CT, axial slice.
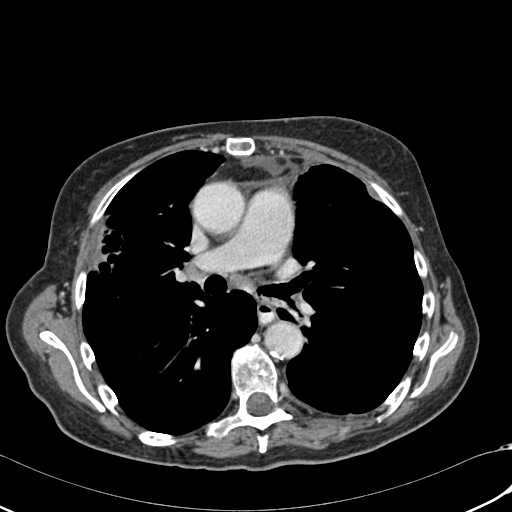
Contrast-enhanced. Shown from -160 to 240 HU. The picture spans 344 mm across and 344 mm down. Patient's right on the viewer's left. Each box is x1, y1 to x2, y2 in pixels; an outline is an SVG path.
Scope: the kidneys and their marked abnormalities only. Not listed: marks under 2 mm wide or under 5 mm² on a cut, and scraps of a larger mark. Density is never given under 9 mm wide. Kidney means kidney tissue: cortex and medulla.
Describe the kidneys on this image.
No kidney is on this slice, which lies roughly 13 cm above the level of the kidneys.